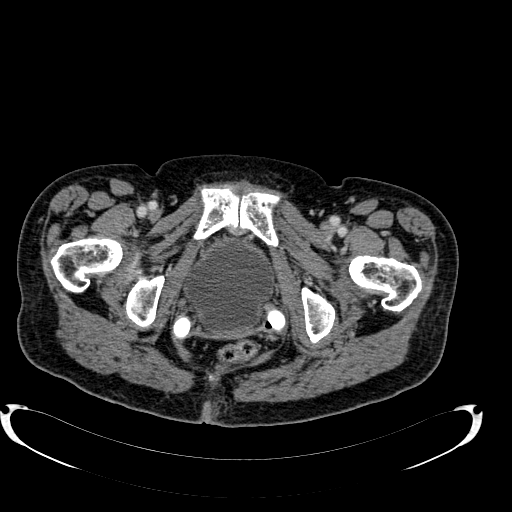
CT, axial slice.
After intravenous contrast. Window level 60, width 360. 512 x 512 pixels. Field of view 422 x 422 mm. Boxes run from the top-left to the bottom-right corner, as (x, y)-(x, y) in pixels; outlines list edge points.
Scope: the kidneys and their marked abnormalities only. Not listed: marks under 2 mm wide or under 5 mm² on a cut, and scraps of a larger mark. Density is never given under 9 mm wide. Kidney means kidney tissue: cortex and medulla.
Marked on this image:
The slice lies below the level of the kidneys, by about 21 cm; no kidney tissue is cut.